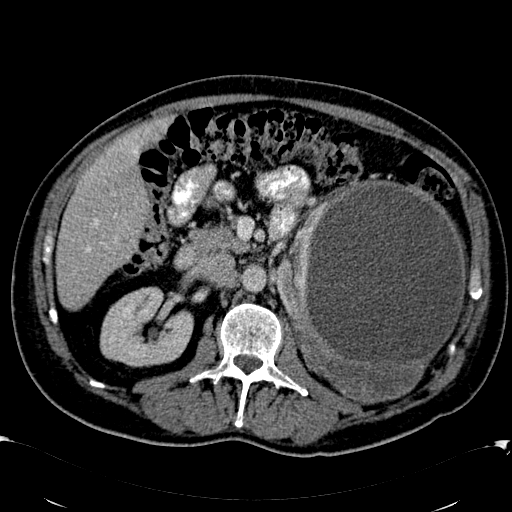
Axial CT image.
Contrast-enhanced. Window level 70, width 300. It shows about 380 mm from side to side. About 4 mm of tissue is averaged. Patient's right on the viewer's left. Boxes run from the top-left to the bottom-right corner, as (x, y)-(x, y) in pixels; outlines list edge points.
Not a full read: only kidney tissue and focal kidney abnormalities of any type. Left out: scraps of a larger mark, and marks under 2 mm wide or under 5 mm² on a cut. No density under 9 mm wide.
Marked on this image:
Right kidney tissue: outline (143, 288) (158, 288) (162, 291) (163, 300) (152, 317) (142, 324) (134, 332) (134, 333) (140, 340) (146, 343) (159, 343) (171, 330) (176, 318) (182, 313) (189, 313) (193, 319) (193, 335) (187, 342) (187, 346) (185, 347) (185, 349) (178, 357) (160, 365) (139, 366) (125, 364) (120, 360) (107, 358) (103, 354) (101, 349) (102, 324) (107, 312) (110, 307) (119, 300); the slice crosses its middle third. Left kidney tissue: outline (333, 192) (334, 193) (321, 208) (316, 223) (309, 235) (305, 275) (305, 300) (307, 309) (317, 326) (323, 340) (330, 345) (337, 353) (345, 358) (356, 361) (363, 361) (369, 364) (383, 365) (416, 359) (433, 354) (427, 366) (410, 389) (401, 396) (388, 402) (363, 404) (349, 399) (329, 382) (312, 372) (303, 360) (297, 348) (295, 338) (285, 309) (285, 305) (285, 304) (283, 306) (278, 293) (278, 269) (280, 268) (280, 265) (284, 262) (286, 256) (289, 256) (289, 250) (300, 235) (312, 211) (323, 198).
[{"finding": "abnormality", "kidney": "left", "size": "140 by 126 mm", "density": "about 15 HU inside, close to water in density", "location": "outline (375, 179) (388, 180) (390, 182) (410, 186) (427, 197) (433, 199) (450, 216) (450, 219) (459, 235) (463, 247) (463, 256) (466, 269) (466, 288) (462, 309) (448, 340) (446, 340) (431, 355) (384, 365) (368, 364) (362, 361) (347, 359) (336, 353) (329, 345) (323, 341) (317, 327) (308, 313) (305, 301) (305, 274) (308, 238) (316, 222) (321, 207) (336, 191) (344, 186) (349, 184) (356, 184) (365, 180)"}]
No abnormality is recorded in the right kidney on this cut.